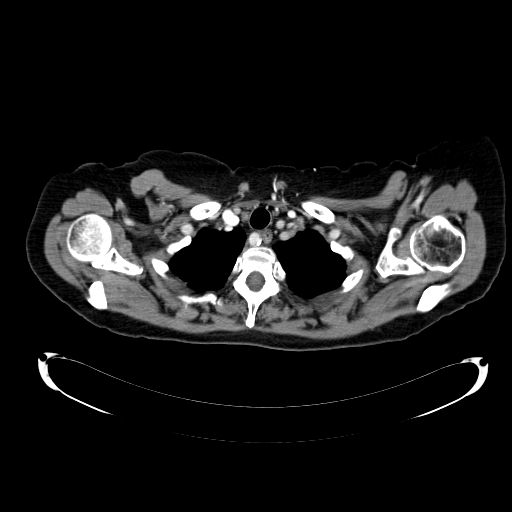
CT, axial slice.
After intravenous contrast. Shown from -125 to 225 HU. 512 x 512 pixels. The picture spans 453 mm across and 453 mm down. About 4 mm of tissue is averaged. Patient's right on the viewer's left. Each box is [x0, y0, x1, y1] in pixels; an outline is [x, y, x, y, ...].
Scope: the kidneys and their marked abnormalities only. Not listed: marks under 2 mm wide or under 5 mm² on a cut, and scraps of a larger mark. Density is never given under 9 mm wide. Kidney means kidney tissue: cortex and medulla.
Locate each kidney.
No kidney is on this slice, which lies roughly 25 cm above the level of the kidneys.
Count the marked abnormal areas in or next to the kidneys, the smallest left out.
None.